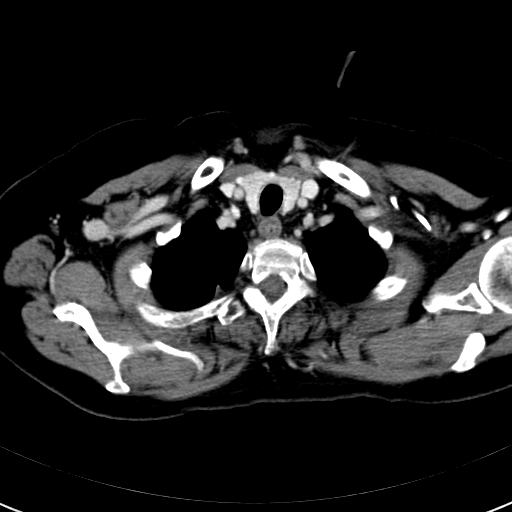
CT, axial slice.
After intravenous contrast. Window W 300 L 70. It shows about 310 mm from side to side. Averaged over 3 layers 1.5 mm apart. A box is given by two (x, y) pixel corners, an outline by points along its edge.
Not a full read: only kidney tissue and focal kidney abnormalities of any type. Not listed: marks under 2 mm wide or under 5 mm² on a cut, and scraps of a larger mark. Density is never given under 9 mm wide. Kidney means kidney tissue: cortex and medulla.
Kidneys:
No kidney is on this slice, which lies about 23 cm above the level of the kidneys.